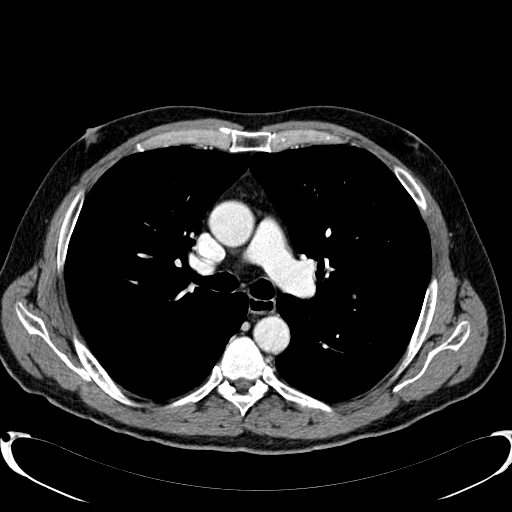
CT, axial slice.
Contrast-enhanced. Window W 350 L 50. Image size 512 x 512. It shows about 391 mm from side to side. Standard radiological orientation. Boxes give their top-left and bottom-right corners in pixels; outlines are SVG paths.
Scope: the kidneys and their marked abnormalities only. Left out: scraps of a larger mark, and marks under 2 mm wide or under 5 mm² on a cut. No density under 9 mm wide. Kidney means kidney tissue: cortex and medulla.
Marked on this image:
No kidney is on this slice, which lies about 19 cm above the level of the kidney.